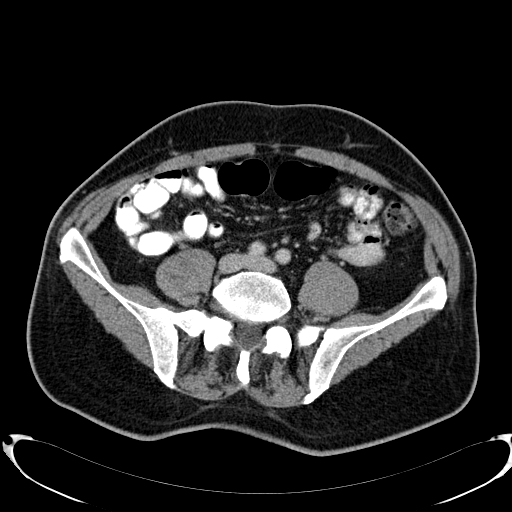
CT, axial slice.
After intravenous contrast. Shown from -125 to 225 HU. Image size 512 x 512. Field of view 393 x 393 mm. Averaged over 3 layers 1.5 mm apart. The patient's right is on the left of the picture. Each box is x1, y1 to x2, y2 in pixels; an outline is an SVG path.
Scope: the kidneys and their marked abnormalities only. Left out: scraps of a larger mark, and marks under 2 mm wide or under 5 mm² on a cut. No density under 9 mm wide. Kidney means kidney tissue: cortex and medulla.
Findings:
The slice lies below the level of the kidneys, by roughly 4 cm; no kidney tissue is cut.